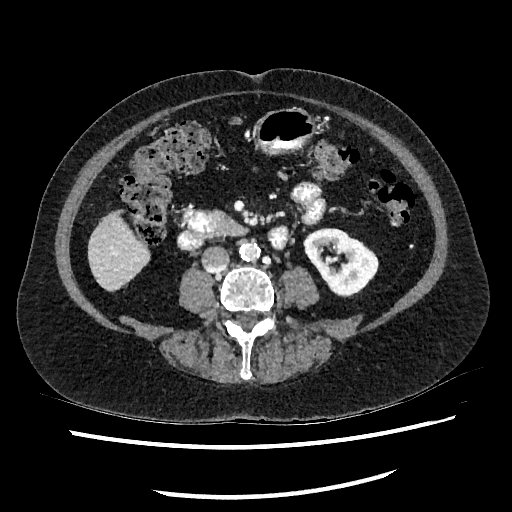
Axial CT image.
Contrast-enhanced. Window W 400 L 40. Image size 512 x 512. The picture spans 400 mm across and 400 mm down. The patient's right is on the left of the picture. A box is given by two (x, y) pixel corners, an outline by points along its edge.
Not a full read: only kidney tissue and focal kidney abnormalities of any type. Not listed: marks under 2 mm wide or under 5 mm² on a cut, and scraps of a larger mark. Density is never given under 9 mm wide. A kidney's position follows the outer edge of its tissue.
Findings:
No right kidney on this image. Left kidney tissue: outline (326, 228) (339, 229) (344, 231) (347, 235) (351, 238) (356, 239) (361, 245) (377, 257) (378, 266) (376, 269) (375, 276) (365, 286) (356, 291) (352, 295) (341, 295) (334, 292) (323, 279) (319, 270) (306, 254) (304, 248) (304, 240) (315, 231).
The left kidney shows no marked focal lesion here.